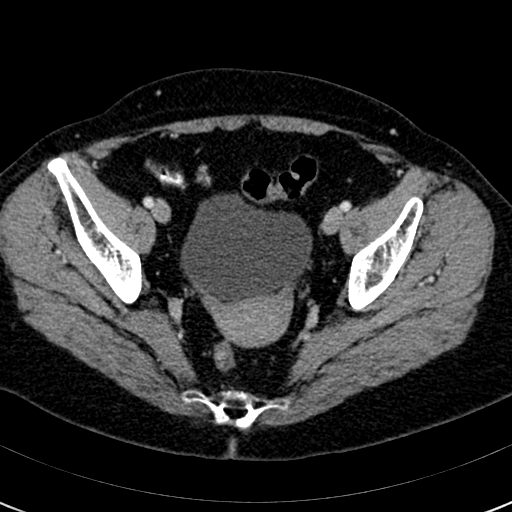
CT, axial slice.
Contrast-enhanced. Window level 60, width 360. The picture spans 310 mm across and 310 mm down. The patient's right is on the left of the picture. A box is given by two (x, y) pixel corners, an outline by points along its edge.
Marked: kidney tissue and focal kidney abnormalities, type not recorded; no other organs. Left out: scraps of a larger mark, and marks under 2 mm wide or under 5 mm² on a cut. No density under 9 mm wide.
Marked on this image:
This slice is about 15 cm below the level of the kidneys and shows no kidney.